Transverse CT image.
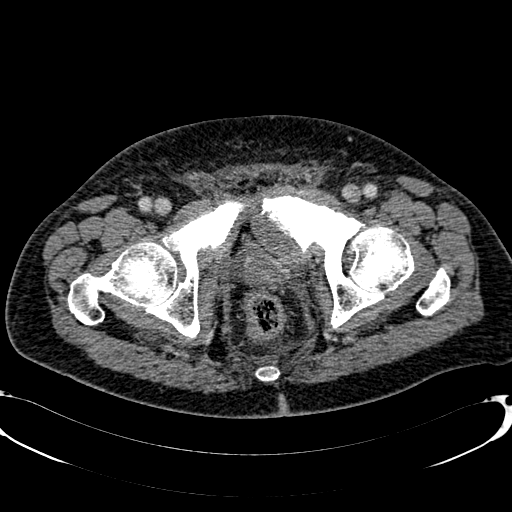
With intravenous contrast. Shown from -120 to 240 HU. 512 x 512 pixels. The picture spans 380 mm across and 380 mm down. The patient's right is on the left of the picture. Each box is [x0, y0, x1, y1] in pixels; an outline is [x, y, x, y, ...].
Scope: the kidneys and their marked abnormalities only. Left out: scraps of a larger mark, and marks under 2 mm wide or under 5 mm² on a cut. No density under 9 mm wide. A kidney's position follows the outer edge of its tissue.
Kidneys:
No kidney is on this slice, which lies about 18 cm below the level of the kidneys.